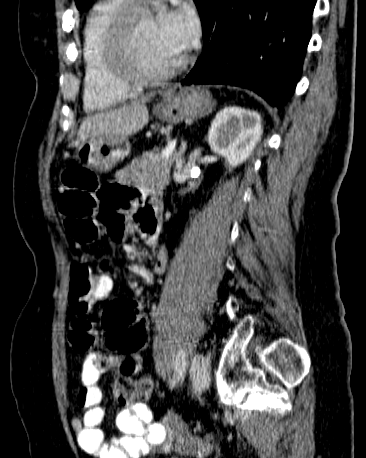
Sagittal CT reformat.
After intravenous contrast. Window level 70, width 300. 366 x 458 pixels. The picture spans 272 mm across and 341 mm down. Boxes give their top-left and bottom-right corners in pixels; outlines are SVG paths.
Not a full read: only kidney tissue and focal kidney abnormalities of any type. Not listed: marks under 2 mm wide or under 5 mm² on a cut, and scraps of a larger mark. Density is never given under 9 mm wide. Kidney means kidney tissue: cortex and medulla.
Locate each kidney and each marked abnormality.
Left kidney x1=206 y1=105 x2=264 y2=167.
No focal abnormality is marked in the left kidney on this image.